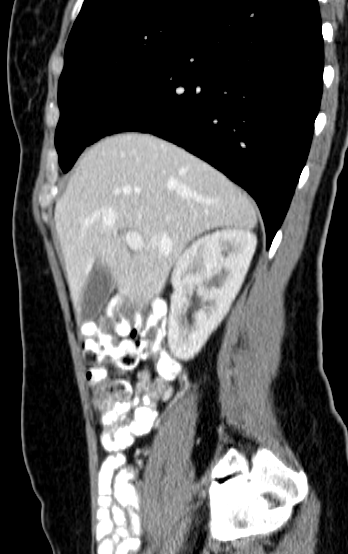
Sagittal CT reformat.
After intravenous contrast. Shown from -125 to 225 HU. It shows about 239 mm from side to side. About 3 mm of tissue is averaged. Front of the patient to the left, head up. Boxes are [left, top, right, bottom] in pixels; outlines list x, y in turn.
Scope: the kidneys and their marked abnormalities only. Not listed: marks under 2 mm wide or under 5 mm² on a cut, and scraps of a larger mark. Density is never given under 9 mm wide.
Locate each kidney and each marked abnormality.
Right kidney tissue: outline [228, 228, 251, 232, 257, 237, 256, 251, 251, 260, 250, 268, 245, 275, 244, 282, 238, 294, 235, 297, 226, 317, 224, 318, 221, 324, 209, 336, 203, 345, 202, 349, 195, 357, 191, 360, 181, 361, 174, 356, 168, 345, 168, 318, 170, 316, 171, 296, 173, 294, 171, 279, 175, 265, 190, 246, 201, 237, 212, 232].
No focal abnormality is recorded in the right kidney on this cut.